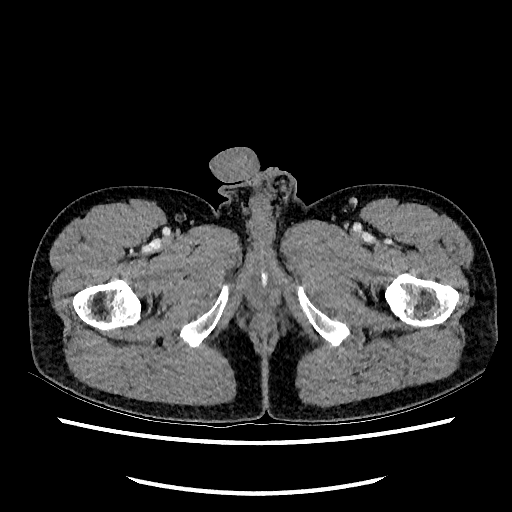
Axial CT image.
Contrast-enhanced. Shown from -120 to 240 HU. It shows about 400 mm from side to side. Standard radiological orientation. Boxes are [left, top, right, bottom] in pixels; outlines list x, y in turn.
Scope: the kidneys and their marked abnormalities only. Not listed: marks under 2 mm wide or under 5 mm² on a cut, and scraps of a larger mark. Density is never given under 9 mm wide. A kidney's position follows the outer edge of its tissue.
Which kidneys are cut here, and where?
No kidney is on this slice, which lies about 24 cm below the level of the kidneys.
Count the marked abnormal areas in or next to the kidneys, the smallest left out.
None.